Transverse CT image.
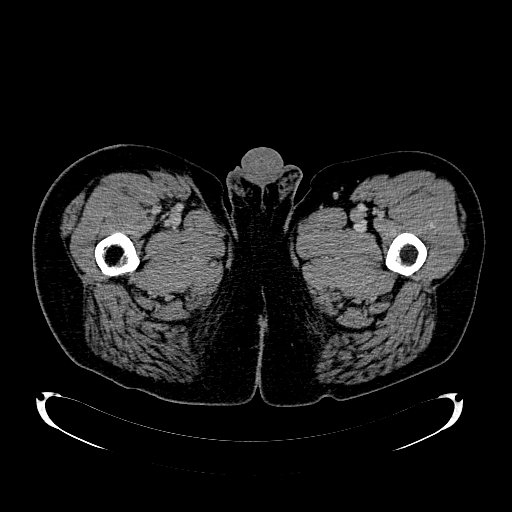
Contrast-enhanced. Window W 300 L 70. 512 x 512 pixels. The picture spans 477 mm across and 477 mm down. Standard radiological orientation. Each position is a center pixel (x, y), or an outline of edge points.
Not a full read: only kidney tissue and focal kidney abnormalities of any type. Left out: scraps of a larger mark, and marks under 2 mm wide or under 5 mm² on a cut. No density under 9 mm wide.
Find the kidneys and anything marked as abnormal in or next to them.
No kidney is on this slice, which lies about 29 cm below the level of the kidneys.